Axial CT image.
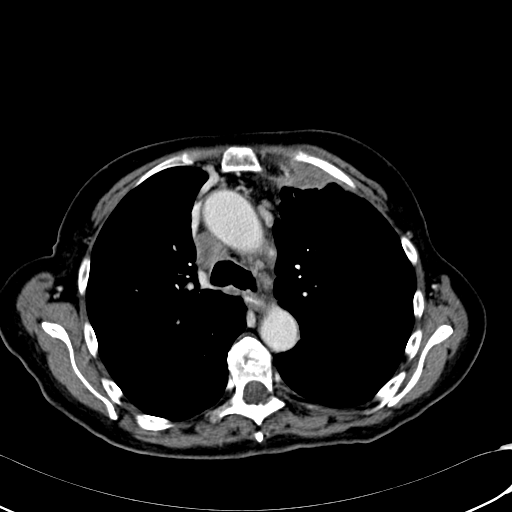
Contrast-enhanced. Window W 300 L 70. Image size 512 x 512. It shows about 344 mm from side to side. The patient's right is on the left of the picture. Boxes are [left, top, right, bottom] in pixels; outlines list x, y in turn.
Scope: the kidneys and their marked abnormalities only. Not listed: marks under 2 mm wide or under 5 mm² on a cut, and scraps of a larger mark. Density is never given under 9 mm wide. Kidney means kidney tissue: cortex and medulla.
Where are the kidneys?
No kidney is on this slice, which lies about 15 cm above the level of the kidneys.
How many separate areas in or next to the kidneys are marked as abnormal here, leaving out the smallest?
None.